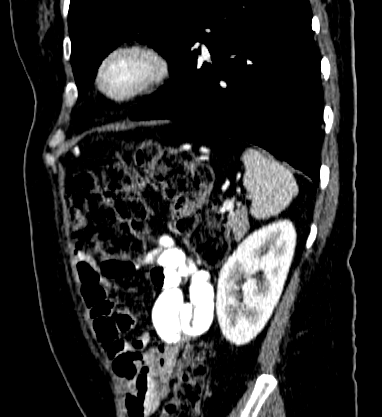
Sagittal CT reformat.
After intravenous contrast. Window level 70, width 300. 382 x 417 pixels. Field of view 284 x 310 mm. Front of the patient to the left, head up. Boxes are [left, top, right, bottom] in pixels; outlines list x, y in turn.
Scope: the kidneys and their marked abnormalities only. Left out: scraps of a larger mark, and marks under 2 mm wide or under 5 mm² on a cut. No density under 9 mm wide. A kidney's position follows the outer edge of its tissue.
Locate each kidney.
Left kidney [214, 218, 298, 349].
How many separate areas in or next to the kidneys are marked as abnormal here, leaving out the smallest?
None.
The left kidney shows no marked focal lesion here.